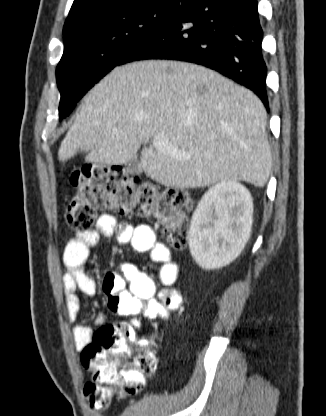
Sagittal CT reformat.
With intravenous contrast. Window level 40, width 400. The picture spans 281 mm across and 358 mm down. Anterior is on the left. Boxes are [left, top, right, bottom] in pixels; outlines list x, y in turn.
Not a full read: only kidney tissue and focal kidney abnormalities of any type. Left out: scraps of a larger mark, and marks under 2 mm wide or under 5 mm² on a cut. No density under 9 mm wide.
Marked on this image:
Right kidney [185, 179, 255, 272].
No abnormality is recorded in the right kidney on this cut.